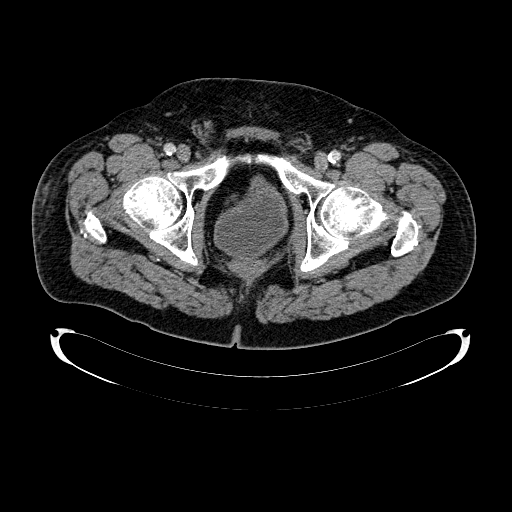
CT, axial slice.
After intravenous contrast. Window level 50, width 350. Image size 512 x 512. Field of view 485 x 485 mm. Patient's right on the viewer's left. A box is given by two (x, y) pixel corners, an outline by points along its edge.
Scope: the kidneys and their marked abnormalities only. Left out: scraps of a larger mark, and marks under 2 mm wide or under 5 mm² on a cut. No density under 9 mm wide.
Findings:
The slice lies below the level of the kidneys, by about 16 cm; no kidney tissue is cut.